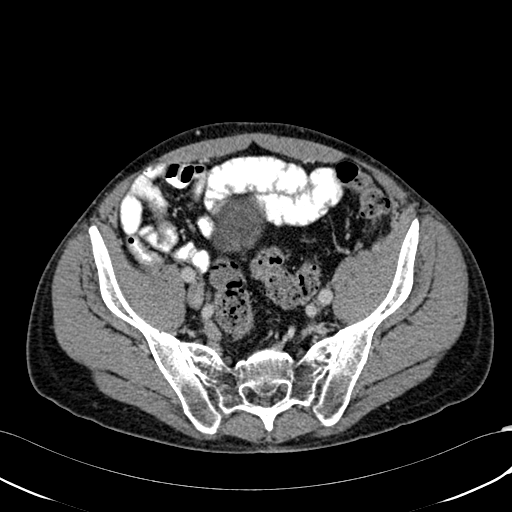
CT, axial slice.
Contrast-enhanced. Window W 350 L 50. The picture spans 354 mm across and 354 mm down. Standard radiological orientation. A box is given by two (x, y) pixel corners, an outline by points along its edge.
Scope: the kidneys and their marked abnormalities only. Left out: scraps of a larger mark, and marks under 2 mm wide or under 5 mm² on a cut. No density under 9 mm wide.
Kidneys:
No kidney is on this slice, which lies about 9 cm below the level of the kidneys.